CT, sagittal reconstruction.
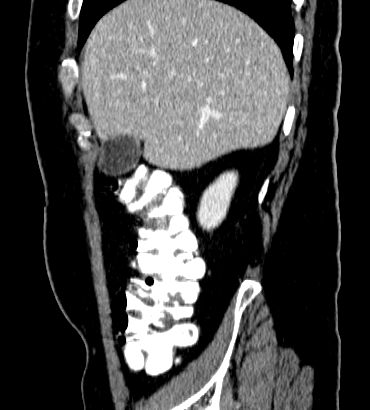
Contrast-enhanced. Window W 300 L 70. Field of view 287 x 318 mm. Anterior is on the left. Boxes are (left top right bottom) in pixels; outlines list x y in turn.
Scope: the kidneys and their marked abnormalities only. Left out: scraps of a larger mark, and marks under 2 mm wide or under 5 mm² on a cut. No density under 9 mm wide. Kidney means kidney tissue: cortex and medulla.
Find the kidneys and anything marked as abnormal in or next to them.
Right kidney tissue: (196 170 240 230).
No focal abnormality is marked in the right kidney on this image.